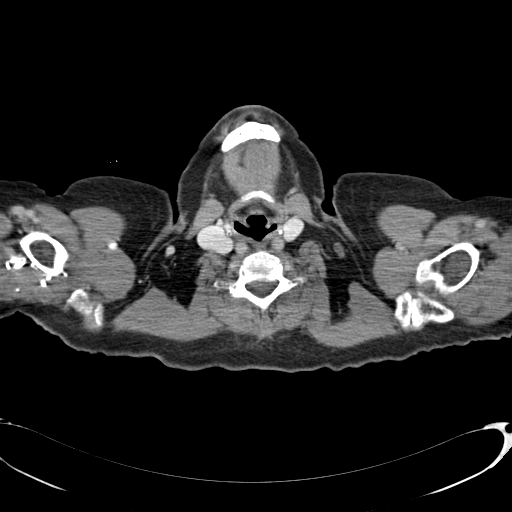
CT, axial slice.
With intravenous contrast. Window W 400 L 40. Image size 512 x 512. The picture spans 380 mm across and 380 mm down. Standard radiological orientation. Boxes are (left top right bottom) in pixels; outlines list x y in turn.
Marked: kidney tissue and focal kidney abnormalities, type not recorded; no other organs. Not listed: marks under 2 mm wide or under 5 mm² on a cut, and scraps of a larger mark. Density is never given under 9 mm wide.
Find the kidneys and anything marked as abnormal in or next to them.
The slice lies above the level of the kidneys, by roughly 29 cm; no kidney tissue is cut.